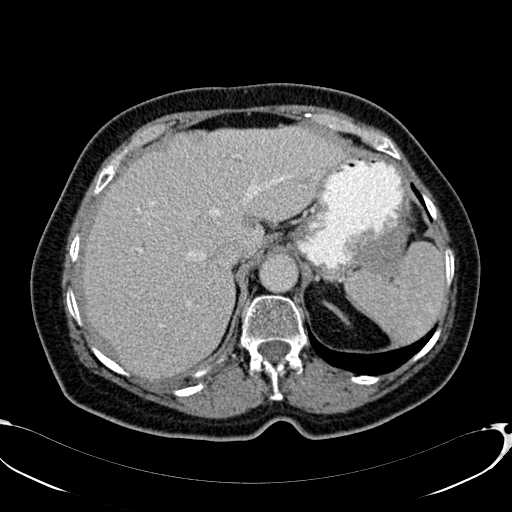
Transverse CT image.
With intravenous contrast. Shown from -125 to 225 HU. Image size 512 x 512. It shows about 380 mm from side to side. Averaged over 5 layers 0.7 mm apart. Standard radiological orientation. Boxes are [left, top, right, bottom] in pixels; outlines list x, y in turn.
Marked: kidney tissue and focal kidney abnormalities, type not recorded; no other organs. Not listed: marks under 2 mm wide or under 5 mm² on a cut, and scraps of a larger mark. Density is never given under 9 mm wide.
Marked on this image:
This slice is roughly 3 cm above the level of the kidneys and shows no kidney.